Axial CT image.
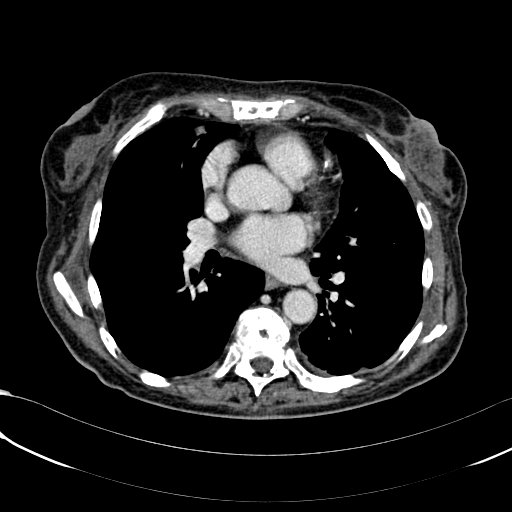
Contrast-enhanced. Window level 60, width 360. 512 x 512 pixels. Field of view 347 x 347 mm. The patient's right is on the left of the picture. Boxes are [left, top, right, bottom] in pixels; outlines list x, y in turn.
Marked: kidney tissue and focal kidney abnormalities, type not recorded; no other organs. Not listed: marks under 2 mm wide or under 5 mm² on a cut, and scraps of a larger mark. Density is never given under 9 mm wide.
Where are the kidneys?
The slice lies above the level of the kidneys, by about 9 cm; no kidney tissue is cut.
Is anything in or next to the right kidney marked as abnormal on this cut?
No.
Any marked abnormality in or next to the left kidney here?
No.